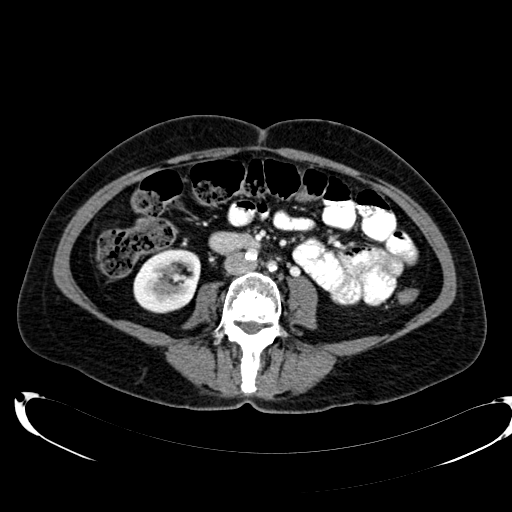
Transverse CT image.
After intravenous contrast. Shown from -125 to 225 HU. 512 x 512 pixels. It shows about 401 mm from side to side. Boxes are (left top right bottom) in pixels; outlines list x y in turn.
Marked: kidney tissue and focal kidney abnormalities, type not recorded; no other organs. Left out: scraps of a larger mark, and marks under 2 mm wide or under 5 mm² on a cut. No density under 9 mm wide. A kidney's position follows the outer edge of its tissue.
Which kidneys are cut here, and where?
The right renal parenchyma is at (132 248 201 313). No left kidney on this image.
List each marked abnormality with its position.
No focal abnormality is marked in the right kidney on this image.